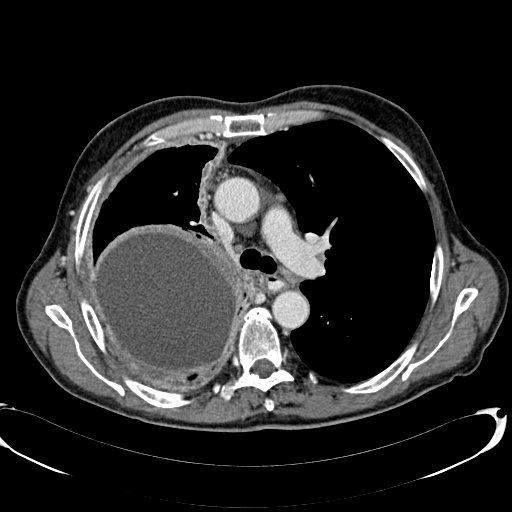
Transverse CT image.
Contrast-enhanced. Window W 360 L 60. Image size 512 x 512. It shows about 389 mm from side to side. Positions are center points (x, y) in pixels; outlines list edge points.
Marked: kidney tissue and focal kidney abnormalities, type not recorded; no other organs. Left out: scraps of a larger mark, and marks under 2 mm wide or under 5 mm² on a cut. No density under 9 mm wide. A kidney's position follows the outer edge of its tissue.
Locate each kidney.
No kidney is on this slice, which lies roughly 17 cm above the level of the kidney.
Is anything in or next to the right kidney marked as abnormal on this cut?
No.
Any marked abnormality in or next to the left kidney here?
No.